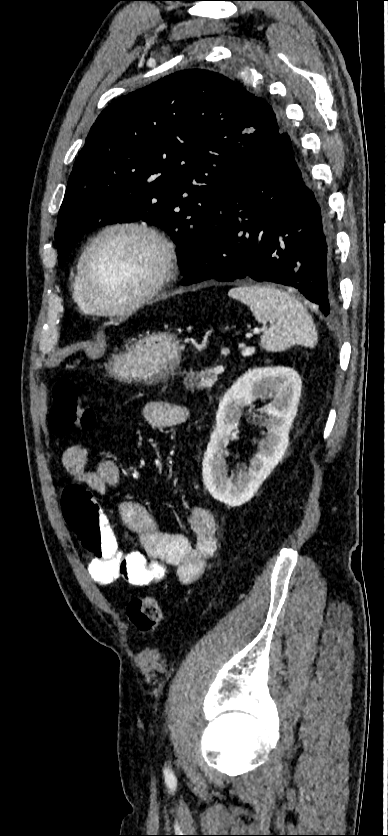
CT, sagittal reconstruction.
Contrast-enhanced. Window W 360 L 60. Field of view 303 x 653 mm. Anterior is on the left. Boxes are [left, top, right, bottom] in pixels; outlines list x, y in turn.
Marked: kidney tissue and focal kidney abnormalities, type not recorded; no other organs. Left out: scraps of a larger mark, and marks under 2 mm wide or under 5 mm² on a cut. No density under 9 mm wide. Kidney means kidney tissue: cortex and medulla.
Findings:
Left kidney tissue: outline [266, 366, 284, 366, 286, 368, 293, 369, 299, 375, 302, 381, 301, 398, 298, 403, 298, 409, 292, 427, 289, 431, 289, 445, 286, 449, 283, 459, 262, 483, 254, 496, 242, 506, 228, 507, 225, 504, 217, 501, 207, 491, 203, 483, 202, 475, 203, 457, 205, 455, 211, 434, 215, 428, 216, 412, 219, 407, 221, 398, 240, 376, 245, 374, 248, 370, 253, 368, 264, 368].
No focal lesion is recorded in the left kidney on this cut.